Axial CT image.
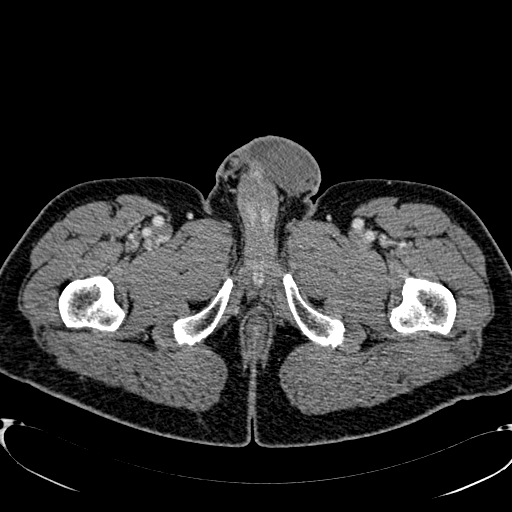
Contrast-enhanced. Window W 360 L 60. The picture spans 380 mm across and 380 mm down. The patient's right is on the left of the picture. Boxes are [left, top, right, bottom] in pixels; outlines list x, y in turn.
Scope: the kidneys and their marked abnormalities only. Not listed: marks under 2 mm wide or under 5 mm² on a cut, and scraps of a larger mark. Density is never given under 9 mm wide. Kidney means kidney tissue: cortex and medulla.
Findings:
No kidney is on this slice, which lies roughly 24 cm below the level of the kidney.